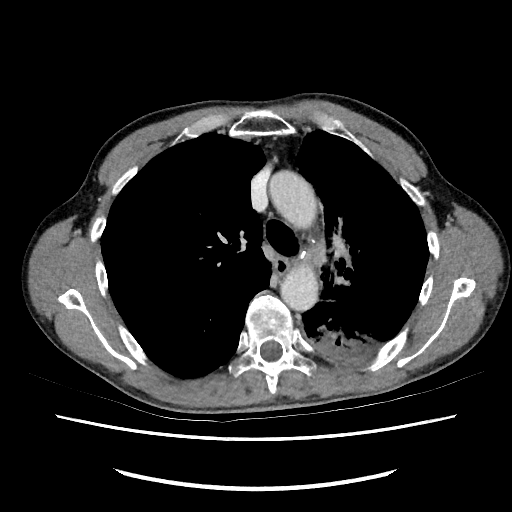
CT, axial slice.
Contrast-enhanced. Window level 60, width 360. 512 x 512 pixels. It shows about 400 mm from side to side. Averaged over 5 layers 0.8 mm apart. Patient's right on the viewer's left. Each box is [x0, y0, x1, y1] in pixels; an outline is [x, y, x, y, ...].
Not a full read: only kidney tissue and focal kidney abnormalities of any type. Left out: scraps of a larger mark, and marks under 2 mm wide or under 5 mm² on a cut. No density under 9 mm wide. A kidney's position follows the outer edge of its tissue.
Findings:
This slice is roughly 18 cm above the level of the kidneys and shows no kidney.